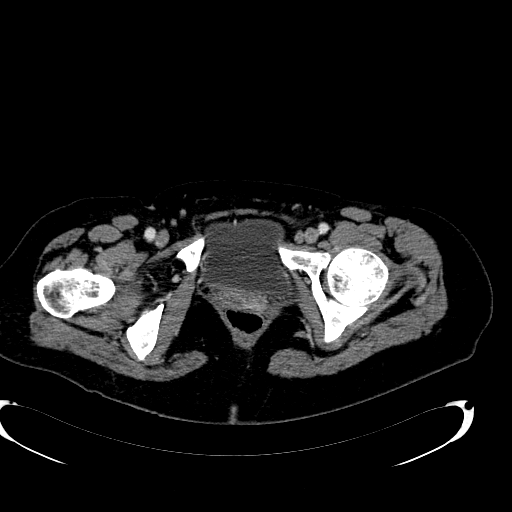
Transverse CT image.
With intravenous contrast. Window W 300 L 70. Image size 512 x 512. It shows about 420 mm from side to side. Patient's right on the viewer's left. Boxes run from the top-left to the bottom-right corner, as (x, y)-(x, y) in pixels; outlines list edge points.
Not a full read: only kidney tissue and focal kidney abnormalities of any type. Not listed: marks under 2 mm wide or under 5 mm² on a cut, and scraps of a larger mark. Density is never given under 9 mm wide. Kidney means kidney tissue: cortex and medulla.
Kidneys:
This slice is about 20 cm below the level of the kidneys and shows no kidney.